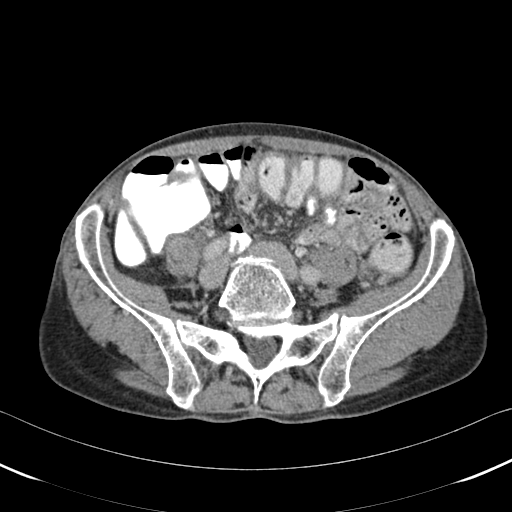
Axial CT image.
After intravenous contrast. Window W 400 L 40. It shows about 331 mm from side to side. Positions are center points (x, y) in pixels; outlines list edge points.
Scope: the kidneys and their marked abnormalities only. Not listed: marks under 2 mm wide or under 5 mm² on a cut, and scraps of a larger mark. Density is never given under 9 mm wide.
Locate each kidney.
This slice is less than 3 cm below the level of the kidneys and shows no kidney.
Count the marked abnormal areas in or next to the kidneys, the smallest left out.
None.